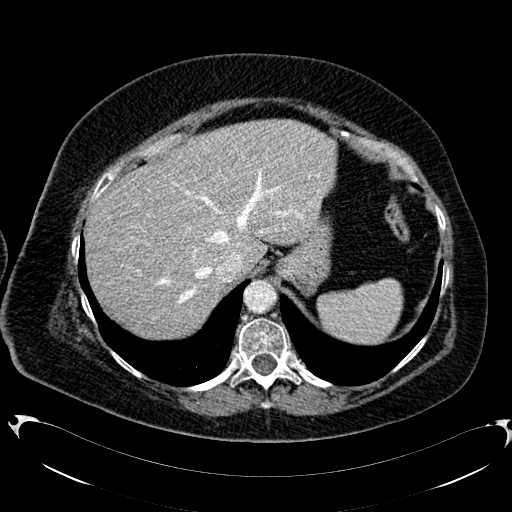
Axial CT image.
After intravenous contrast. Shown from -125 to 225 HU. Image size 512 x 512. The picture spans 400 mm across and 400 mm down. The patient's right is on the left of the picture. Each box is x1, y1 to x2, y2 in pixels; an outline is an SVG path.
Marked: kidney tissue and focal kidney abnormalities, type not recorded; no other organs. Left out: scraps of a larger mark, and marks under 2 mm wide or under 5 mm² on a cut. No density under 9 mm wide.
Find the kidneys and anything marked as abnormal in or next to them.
This slice is about 4 cm above the level of the kidneys and shows no kidney.